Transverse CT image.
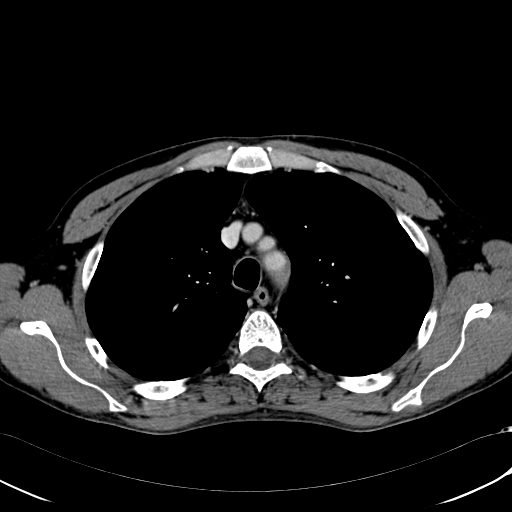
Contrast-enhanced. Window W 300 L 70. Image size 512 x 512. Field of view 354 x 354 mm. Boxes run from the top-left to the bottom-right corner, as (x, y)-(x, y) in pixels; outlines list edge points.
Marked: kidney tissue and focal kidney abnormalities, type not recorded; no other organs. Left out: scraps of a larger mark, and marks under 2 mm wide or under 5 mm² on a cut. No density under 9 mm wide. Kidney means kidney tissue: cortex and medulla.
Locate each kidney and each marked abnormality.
The slice lies above the level of the kidneys, by about 23 cm; no kidney tissue is cut.